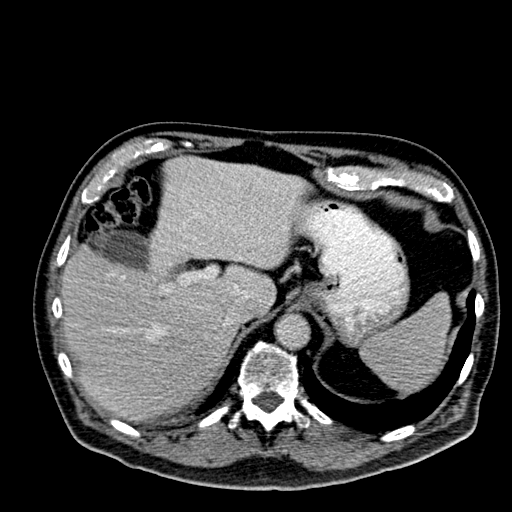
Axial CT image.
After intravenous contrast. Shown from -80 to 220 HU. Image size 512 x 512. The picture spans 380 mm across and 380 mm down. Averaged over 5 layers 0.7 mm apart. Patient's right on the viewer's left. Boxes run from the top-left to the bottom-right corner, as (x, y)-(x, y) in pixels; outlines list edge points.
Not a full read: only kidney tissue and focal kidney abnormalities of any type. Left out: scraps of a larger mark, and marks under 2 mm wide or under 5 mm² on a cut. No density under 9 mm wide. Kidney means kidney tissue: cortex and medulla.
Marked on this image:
The slice lies above the level of the kidney, by about 3 cm; no kidney tissue is cut.